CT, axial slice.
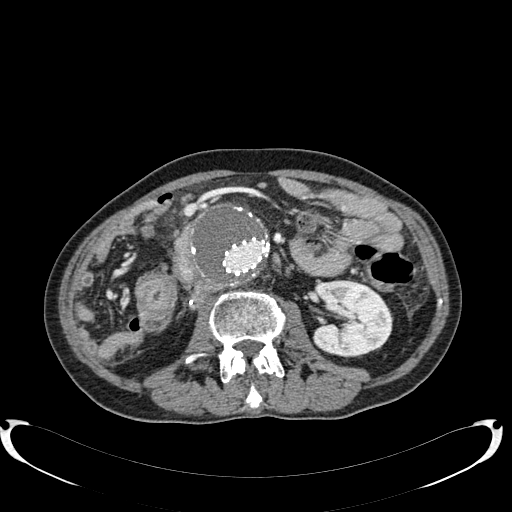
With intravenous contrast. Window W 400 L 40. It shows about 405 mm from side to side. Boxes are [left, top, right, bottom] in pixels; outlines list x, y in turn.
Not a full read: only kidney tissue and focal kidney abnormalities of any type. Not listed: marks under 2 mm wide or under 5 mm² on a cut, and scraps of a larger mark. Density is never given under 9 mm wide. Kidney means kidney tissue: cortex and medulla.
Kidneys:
The right renal fossa holds no kidney. Left kidney tissue: outline [339, 281, 349, 281, 364, 284, 371, 290, 377, 292, 386, 303, 392, 316, 392, 330, 386, 343, 381, 348, 371, 351, 368, 354, 360, 355, 359, 357, 343, 357, 342, 355, 327, 353, 315, 344, 314, 334, 316, 329, 318, 329, 319, 327, 334, 325, 339, 329, 342, 329, 345, 324, 348, 324, 349, 322, 353, 321, 358, 322, 360, 320, 358, 316, 351, 311, 349, 307, 343, 305, 342, 303, 340, 303, 339, 305, 336, 303, 337, 302, 333, 300, 324, 301, 316, 292, 316, 286, 319, 283], at the level of its middle third.
The left kidney shows no marked abnormality here.